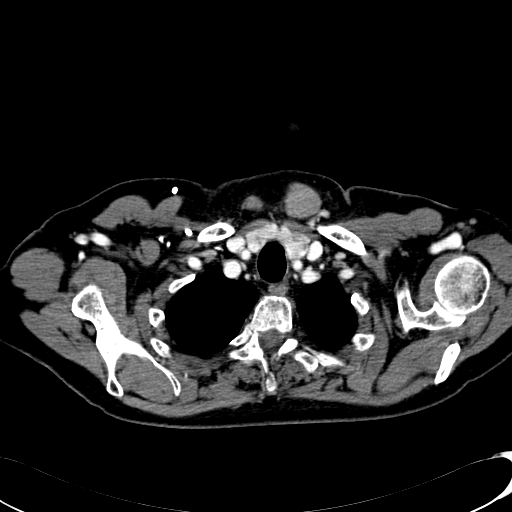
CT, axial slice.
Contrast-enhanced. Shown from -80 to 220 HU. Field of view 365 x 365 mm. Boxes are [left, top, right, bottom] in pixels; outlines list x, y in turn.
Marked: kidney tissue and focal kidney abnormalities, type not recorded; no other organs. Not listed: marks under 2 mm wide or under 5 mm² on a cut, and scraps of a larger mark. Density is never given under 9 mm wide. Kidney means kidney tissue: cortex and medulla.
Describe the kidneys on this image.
The slice lies above the level of the kidneys, by roughly 22 cm; no kidney tissue is cut.